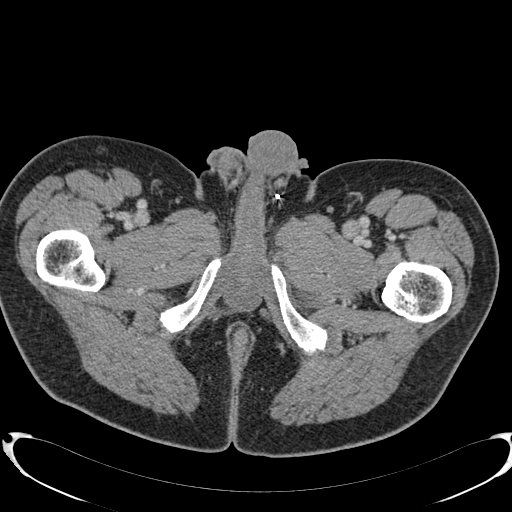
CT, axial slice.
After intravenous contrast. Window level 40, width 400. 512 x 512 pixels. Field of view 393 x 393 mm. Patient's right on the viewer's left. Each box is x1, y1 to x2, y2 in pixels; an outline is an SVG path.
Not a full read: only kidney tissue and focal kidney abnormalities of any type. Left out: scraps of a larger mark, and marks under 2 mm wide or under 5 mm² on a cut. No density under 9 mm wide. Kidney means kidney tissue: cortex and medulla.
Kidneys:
This slice is about 23 cm below the level of the kidneys and shows no kidney.